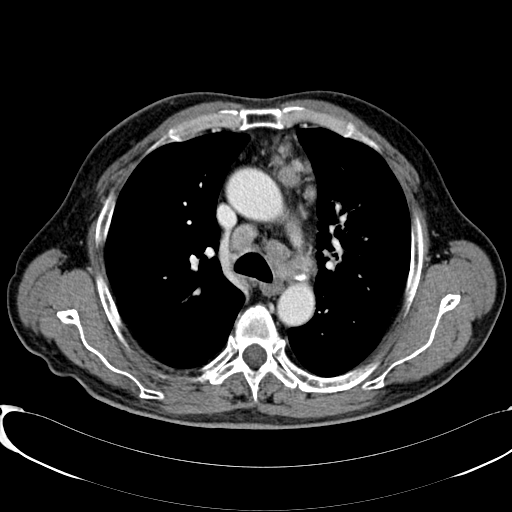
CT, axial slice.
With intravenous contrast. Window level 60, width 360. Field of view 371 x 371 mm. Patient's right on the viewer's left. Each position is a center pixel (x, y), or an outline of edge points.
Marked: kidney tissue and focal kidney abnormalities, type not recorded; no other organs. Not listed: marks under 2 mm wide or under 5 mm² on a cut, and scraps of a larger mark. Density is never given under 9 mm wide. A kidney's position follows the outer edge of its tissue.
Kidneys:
The slice lies above the level of the kidneys, by about 17 cm; no kidney tissue is cut.